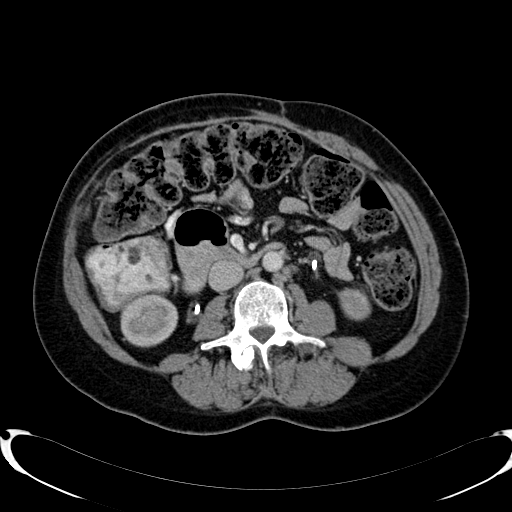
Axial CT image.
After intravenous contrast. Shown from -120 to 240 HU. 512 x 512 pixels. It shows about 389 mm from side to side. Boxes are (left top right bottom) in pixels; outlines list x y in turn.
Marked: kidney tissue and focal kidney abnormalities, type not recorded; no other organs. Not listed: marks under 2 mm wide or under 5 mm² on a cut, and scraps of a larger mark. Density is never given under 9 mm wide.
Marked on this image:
Right kidney tissue: outline (145 296 159 296 173 304 172 306 177 311 177 327 172 336 168 341 153 346 139 346 128 341 121 327 122 314 129 304 134 300), cut through its lower pole. Left kidney tissue: outline (346 288 354 288 355 290 365 292 367 298 369 299 371 307 370 315 366 319 353 320 346 316 344 310 342 309 340 300 341 292 345 290), at the level of its lower pole.
No abnormality is recorded in either kidney on this cut.